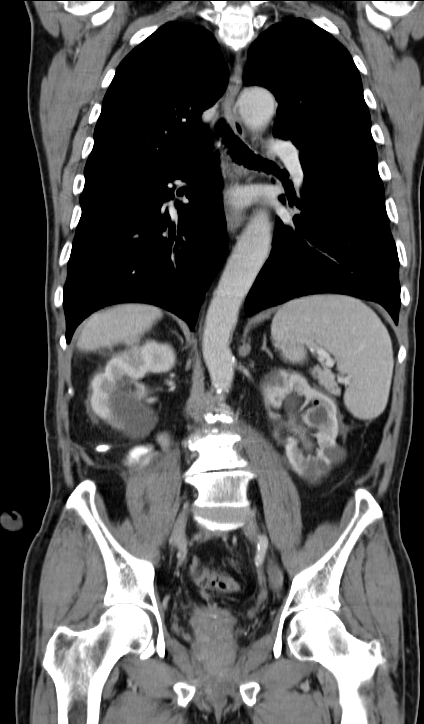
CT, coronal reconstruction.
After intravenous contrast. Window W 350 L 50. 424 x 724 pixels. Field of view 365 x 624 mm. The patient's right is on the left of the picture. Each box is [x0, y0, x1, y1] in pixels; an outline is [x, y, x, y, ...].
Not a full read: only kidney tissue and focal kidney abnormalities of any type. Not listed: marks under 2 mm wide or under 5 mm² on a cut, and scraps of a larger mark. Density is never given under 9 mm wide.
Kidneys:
Right kidney tissue: outline [147, 340, 160, 341, 170, 345, 175, 352, 176, 361, 173, 367, 167, 372, 155, 373, 152, 371, 148, 371, 141, 377, 139, 382, 127, 383, 127, 387, 125, 389, 120, 390, 116, 395, 111, 398, 109, 401, 110, 415, 113, 418, 116, 418, 121, 426, 121, 431, 114, 431, 112, 430, 112, 427, 110, 425, 101, 422, 94, 414, 89, 399, 90, 384, 94, 377, 104, 367, 107, 358, 112, 357, 114, 356, 112, 355, 112, 352, 126, 352, 133, 347, 132, 345, 128, 344, 130, 341, 139, 341, 139, 344, 142, 345]. Left kidney tissue: outline [281, 368, 291, 373, 307, 378, 309, 384, 313, 388, 324, 395, 334, 397, 337, 399, 337, 420, 340, 427, 337, 437, 338, 444, 337, 446, 327, 448, 323, 452, 324, 454, 331, 461, 332, 468, 327, 468, 324, 462, 315, 460, 309, 461, 301, 466, 300, 467, 304, 472, 302, 477, 298, 477, 293, 471, 285, 452, 285, 444, 287, 442, 287, 439, 294, 438, 299, 441, 299, 449, 303, 452, 304, 456, 316, 456, 316, 451, 318, 450, 319, 447, 316, 439, 311, 434, 314, 434, 317, 431, 317, 430, 314, 427, 310, 428, 306, 424, 303, 418, 304, 412, 302, 409, 305, 400, 298, 393, 291, 392, 285, 397, 281, 406, 277, 408, 270, 407, 264, 403, 262, 397, 262, 387, 277, 385, 280, 386, 283, 381, 279, 374, 279, 370].
Lesion of the right kidney, at [83, 398, 100, 424]; only its edge is cut here.
Lesion of the right kidney, at [100, 348, 115, 358]; only its edge is cut here.
The right kidney has a lesion of 46 x 35 mm, medial part, outline [122, 390, 129, 393, 134, 393, 139, 397, 145, 398, 152, 403, 151, 406, 157, 413, 157, 419, 151, 433, 144, 439, 135, 439, 124, 434, 117, 420, 115, 418, 111, 418, 110, 416, 108, 401, 113, 395]; attenuation near 15 HU, close to water in density, hypodense to the adjacent parenchyma (65 HU).
7 x 4 mm lesion of the right kidney, at [139, 337, 146, 346].
The left kidney has a lesion of 18 x 16 mm, medial upper third, at [261, 368, 284, 388]; about 20 HU inside, darker than the nearby kidney tissue (about 95 HU).
Left renal lesion, at [275, 437, 288, 447]; seen only at its margin on this cut.
Lesion of the left kidney, 17 x 15 mm, at [281, 391, 301, 411]; attenuation near 0 HU, near water density.
Lesion of the left kidney, lower third, 26 x 21 mm, outline [314, 460, 325, 462, 327, 467, 331, 469, 324, 474, 321, 473, 318, 483, 313, 485, 309, 484, 303, 478, 304, 474, 300, 468, 302, 464, 308, 461, 313, 461]; attenuation near 25 HU, hypodense to the adjacent parenchyma (75 HU).
Lesion of the left kidney, 19 x 17 mm, at [307, 405, 329, 427]; attenuation near 5 HU, near water density.
20 x 17 mm lesion of the left kidney, at [322, 444, 348, 466]; attenuation near 15 HU, hypodense to the adjacent parenchyma (85 HU).